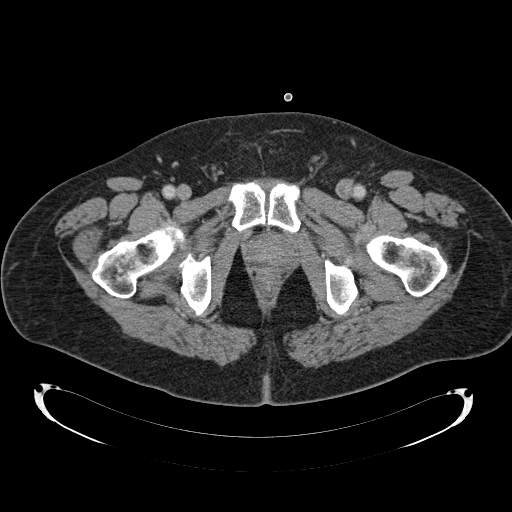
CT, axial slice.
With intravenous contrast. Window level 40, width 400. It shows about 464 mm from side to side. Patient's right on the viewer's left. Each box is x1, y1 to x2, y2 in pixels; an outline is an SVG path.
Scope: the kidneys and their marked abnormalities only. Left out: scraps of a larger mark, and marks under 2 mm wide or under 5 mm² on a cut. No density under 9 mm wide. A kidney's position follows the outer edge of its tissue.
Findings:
The slice lies below the level of the kidneys, by about 21 cm; no kidney tissue is cut.